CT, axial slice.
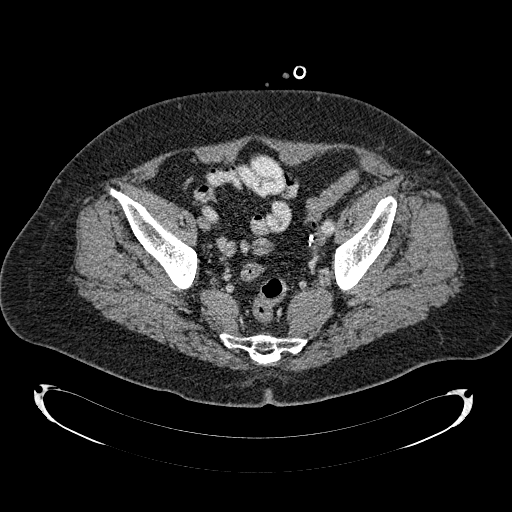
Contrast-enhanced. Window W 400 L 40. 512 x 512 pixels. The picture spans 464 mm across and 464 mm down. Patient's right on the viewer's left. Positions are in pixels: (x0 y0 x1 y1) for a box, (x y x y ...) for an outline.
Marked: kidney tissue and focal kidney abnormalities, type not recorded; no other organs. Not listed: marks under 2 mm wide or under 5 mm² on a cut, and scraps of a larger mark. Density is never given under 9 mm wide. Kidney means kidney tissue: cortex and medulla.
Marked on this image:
No kidney is on this slice, which lies roughly 14 cm below the level of the kidneys.